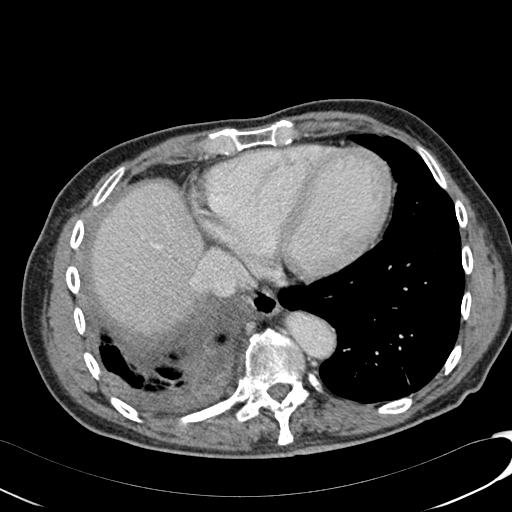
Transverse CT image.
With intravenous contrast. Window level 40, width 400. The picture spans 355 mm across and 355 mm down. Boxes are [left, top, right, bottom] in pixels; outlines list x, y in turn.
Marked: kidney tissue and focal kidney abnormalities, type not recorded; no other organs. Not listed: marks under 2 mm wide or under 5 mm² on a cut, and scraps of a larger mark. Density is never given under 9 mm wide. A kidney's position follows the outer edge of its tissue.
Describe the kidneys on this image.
No kidney is on this slice, which lies roughly 6 cm above the level of the kidneys.